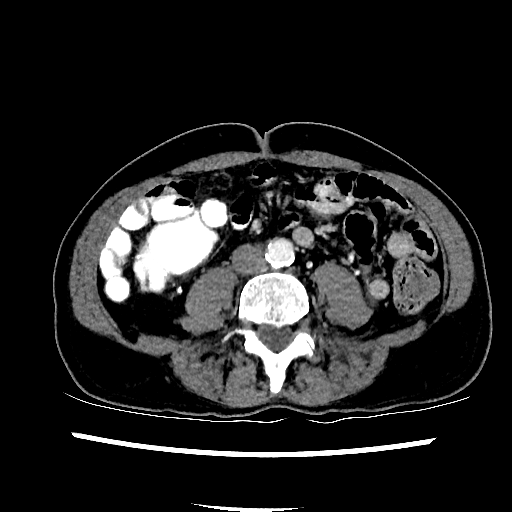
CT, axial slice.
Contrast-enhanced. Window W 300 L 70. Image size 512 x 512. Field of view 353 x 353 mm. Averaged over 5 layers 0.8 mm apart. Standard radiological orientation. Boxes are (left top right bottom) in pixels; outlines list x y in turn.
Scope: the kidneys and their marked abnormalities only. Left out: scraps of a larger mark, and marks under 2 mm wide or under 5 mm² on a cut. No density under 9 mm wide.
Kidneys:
The slice lies below the level of the kidneys, by about 3 cm; no kidney tissue is cut.